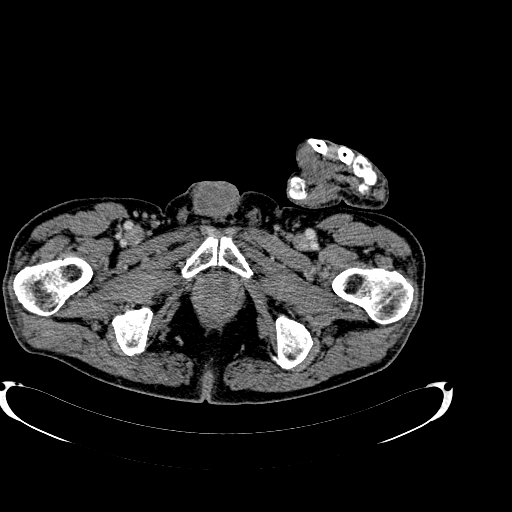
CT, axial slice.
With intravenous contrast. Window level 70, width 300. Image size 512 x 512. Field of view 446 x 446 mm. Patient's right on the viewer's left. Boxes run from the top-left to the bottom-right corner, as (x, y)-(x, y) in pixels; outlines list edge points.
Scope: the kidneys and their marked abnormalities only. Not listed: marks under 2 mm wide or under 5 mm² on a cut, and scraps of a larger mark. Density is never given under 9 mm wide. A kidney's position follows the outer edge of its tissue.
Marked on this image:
No kidney is on this slice, which lies roughly 20 cm below the level of the kidneys.